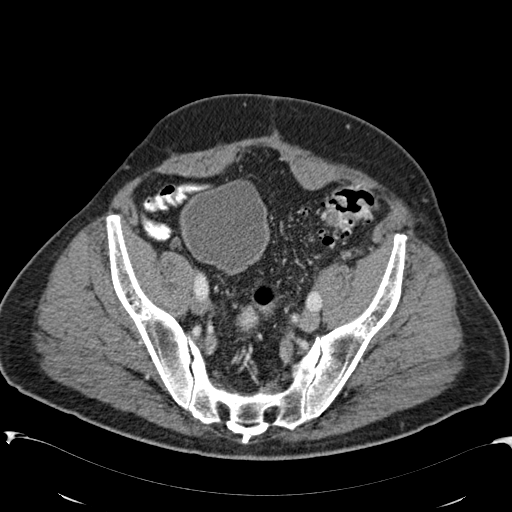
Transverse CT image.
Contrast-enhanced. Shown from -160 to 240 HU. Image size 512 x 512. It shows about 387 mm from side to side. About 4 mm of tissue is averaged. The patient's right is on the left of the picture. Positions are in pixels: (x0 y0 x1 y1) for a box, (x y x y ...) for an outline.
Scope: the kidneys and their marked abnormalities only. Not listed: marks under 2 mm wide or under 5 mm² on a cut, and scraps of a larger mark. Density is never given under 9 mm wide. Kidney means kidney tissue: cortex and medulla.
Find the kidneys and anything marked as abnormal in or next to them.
This slice is roughly 11 cm below the level of the kidneys and shows no kidney.